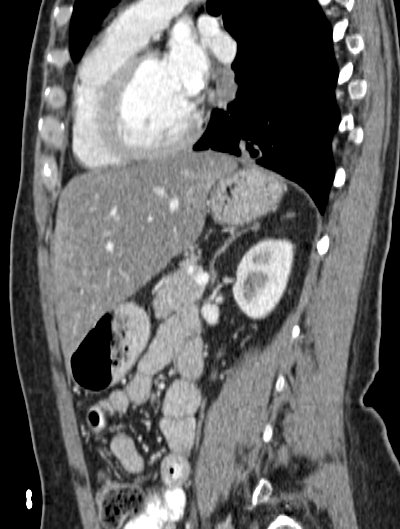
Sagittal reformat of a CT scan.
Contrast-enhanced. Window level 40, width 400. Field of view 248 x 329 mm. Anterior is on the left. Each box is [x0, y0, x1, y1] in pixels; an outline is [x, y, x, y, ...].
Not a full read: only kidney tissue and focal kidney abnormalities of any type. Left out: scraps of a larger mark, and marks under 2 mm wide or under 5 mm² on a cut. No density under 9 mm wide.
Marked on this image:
Left kidney tissue: [231, 237, 294, 318].
No focal abnormality is marked in the left kidney on this image.